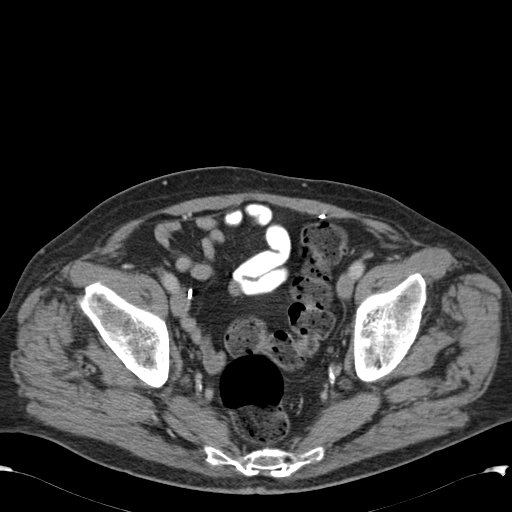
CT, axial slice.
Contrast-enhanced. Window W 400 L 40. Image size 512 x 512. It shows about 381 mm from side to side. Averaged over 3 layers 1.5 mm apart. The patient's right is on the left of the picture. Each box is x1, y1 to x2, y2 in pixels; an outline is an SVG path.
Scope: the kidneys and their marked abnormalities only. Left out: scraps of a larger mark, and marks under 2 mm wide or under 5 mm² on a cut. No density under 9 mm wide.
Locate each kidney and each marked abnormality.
No kidney is on this slice, which lies roughly 14 cm below the level of the kidneys.